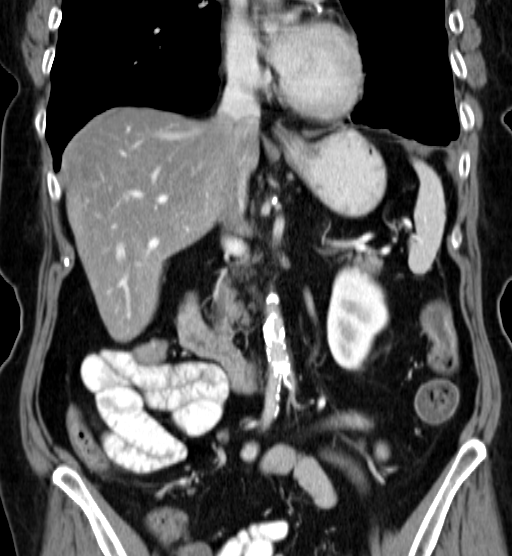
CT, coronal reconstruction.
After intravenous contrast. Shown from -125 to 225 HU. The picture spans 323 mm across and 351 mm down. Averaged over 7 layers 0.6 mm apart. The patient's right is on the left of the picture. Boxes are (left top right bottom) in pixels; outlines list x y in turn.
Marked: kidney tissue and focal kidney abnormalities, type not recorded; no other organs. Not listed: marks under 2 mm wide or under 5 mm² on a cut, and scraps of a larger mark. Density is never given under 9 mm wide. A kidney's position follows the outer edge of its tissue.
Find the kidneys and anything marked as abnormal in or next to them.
The right kidney is not seen on this cut. Left kidney (325 270 389 370).
No focal abnormality is marked in the left kidney on this image.